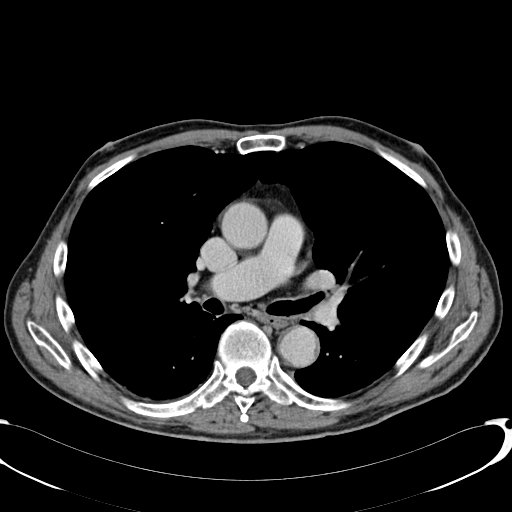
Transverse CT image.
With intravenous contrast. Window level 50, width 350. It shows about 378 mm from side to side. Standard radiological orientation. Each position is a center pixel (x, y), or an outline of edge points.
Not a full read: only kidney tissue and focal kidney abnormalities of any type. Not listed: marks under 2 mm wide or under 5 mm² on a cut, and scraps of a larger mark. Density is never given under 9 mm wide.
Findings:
This slice is about 17 cm above the level of the kidneys and shows no kidney.